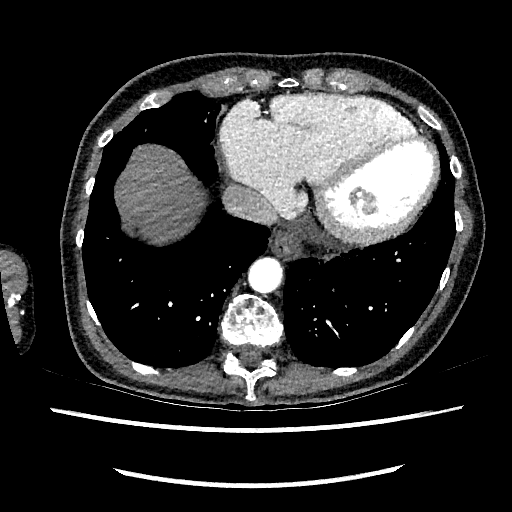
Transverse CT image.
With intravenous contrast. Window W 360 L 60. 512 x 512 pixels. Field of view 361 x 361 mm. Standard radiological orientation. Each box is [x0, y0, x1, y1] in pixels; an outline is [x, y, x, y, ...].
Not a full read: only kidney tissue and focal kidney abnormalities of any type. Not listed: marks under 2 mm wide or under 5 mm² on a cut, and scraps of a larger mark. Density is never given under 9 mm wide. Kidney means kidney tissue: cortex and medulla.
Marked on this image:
This slice is less than 3 cm above the level of the kidneys and shows no kidney.